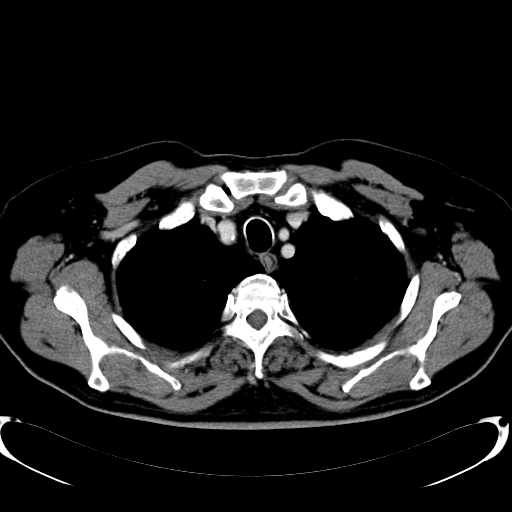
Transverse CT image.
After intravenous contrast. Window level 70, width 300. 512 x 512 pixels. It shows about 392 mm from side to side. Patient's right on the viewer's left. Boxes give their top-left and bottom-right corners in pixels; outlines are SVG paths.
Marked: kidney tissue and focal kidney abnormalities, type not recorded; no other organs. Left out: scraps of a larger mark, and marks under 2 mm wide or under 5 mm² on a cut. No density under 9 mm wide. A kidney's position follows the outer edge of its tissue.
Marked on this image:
This slice is roughly 24 cm above the level of the kidneys and shows no kidney.